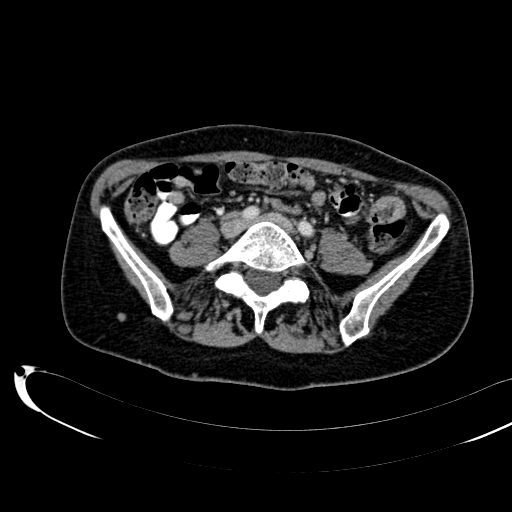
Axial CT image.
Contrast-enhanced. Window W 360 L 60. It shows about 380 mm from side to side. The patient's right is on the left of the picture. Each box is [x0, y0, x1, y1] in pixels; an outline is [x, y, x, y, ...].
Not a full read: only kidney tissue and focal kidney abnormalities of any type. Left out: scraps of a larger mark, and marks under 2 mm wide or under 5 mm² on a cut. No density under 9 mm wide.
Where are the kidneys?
This slice is about 6 cm below the level of the kidneys and shows no kidney.
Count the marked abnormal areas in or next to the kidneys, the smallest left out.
None.